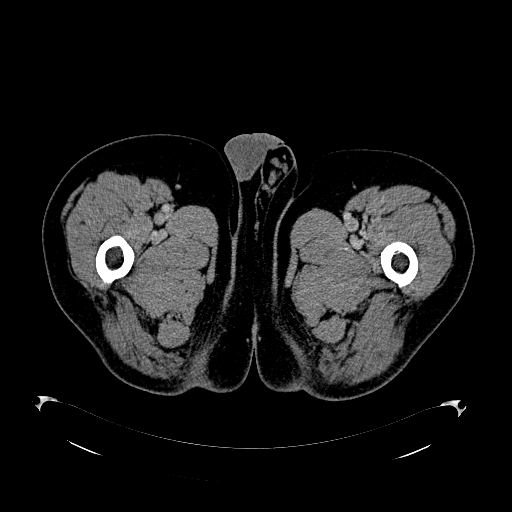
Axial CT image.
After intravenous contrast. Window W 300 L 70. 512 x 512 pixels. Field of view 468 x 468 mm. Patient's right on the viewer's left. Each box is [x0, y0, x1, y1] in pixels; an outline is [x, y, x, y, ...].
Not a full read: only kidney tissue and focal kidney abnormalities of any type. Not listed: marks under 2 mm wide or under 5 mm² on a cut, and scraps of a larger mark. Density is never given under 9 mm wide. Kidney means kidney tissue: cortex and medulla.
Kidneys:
No kidney is on this slice, which lies roughly 32 cm below the level of the kidneys.